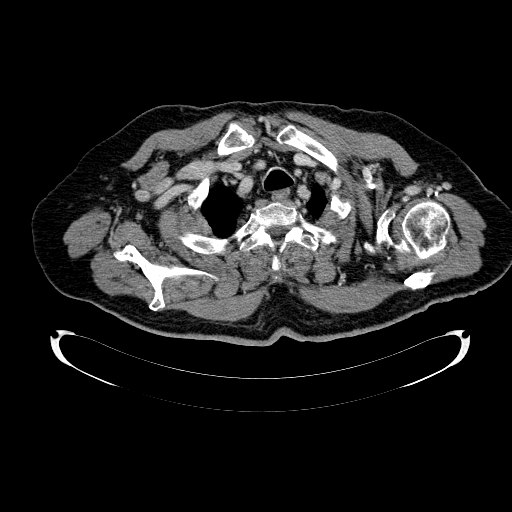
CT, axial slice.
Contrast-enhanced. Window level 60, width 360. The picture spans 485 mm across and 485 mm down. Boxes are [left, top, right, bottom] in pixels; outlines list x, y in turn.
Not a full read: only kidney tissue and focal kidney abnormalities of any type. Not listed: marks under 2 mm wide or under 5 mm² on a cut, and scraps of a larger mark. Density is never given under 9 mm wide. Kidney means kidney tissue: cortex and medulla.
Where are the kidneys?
This slice is about 25 cm above the level of the kidneys and shows no kidney.
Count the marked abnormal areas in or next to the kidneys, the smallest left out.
None.